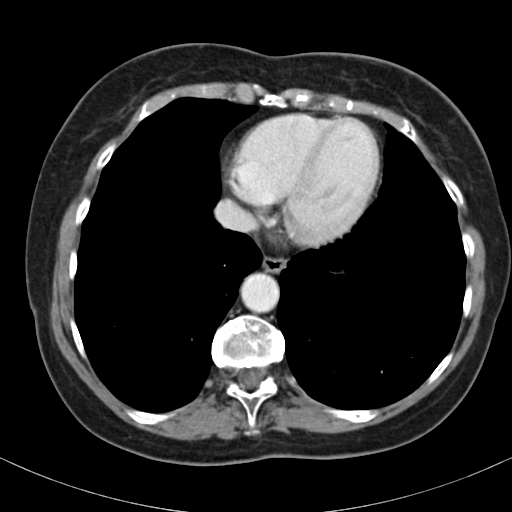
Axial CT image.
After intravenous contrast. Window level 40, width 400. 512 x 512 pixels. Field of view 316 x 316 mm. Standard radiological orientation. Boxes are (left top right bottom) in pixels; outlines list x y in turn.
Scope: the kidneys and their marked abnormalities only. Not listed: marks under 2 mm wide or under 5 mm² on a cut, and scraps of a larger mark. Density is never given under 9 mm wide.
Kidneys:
No kidney is on this slice, which lies less than 3 cm above the level of the kidneys.